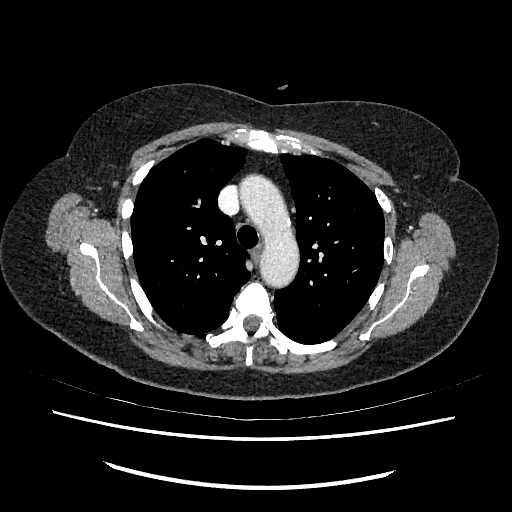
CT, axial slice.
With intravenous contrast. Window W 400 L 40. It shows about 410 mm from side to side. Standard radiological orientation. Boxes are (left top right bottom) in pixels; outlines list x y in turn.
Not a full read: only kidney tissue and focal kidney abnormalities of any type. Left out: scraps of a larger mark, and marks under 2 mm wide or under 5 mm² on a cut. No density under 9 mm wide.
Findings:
The slice lies above the level of the kidneys, by about 17 cm; no kidney tissue is cut.